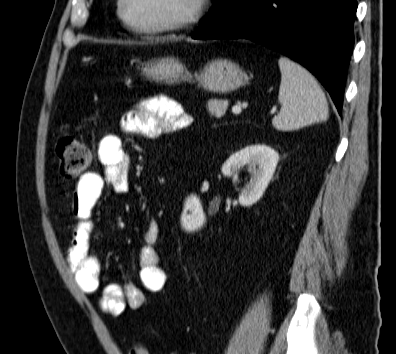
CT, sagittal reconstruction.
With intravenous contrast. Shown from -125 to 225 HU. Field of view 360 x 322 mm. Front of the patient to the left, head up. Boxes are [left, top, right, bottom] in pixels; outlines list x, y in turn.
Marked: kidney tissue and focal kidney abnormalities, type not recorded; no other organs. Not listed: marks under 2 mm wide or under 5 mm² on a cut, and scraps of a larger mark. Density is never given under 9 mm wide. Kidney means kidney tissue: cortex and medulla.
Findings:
Left kidney tissue: in two parts, outline [192, 195, 198, 195, 200, 197, 203, 208, 205, 211, 204, 215, 206, 222, 204, 227, 199, 230, 186, 230, 181, 226, 182, 224, 181, 223, 182, 220, 181, 213, 184, 209, 187, 198] and outline [254, 144, 269, 145, 276, 150, 280, 159, 276, 165, 273, 177, 267, 184, 260, 199, 252, 206, 245, 206, 240, 202, 240, 194, 242, 190, 249, 184, 250, 178, 253, 176, 252, 175, 258, 172, 257, 168, 259, 167, 256, 166, 248, 165, 245, 165, 239, 168, 236, 171, 236, 174, 238, 176, 238, 182, 235, 184, 233, 179, 229, 175, 223, 174, 222, 168, 228, 157, 238, 150].